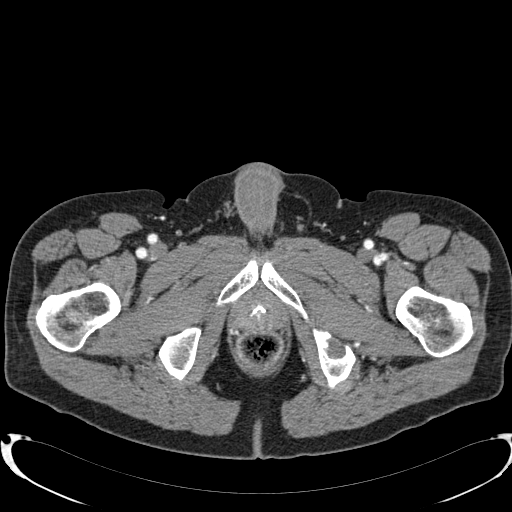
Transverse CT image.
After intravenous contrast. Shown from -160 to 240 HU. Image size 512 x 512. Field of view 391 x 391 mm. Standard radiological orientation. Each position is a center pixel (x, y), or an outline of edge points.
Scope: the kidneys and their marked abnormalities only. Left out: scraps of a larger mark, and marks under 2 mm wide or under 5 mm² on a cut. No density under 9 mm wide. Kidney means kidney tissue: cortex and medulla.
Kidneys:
No kidney is on this slice, which lies about 20 cm below the level of the kidney.